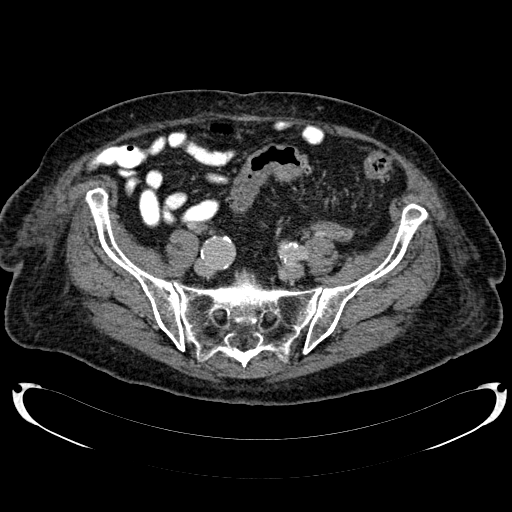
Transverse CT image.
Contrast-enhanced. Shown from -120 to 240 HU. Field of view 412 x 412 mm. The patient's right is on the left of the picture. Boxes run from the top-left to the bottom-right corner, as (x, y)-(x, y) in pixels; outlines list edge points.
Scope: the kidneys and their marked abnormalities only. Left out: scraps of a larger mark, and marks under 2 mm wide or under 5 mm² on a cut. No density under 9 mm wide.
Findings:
No kidney is on this slice, which lies about 7 cm below the level of the kidneys.